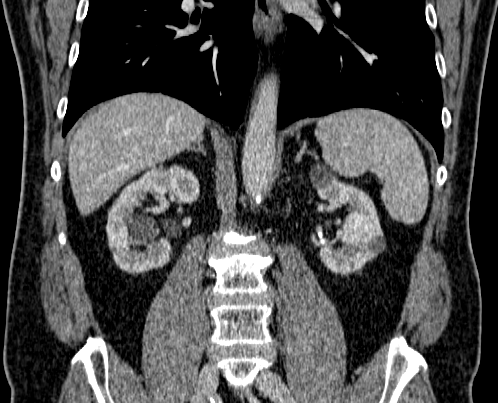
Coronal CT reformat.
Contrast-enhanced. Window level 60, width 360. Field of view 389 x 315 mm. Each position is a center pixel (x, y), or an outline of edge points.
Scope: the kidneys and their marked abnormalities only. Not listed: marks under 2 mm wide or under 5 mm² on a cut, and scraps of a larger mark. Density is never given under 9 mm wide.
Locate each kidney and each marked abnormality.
Right kidney tissue: outline (173, 165) (184, 167) (194, 175) (199, 182) (199, 192) (197, 198) (188, 204) (177, 198) (172, 192) (165, 192) (163, 194) (152, 194) (146, 198) (133, 211) (130, 218) (137, 218) (134, 223) (130, 224) (130, 230) (128, 232) (128, 233) (131, 236) (146, 244) (148, 244) (150, 242) (166, 242) (170, 244) (171, 257) (165, 263) (162, 263) (161, 265) (155, 267) (150, 271) (143, 271) (141, 273) (132, 273) (130, 271) (125, 271) (116, 263) (112, 256) (112, 252) (115, 251) (116, 249) (110, 248) (106, 236) (107, 221) (109, 213) (111, 211) (111, 207) (121, 192) (123, 192) (127, 186) (141, 177) (149, 169) (156, 169) (157, 167) (171, 167). Left kidney tissue: outline (334, 177) (349, 182) (356, 188) (364, 192) (370, 198) (377, 211) (377, 216) (384, 235) (374, 236) (367, 244) (368, 252) (376, 253) (376, 257) (370, 263) (368, 263) (359, 273) (351, 273) (346, 276) (332, 273) (326, 267) (323, 260) (320, 257) (323, 244) (340, 246) (343, 243) (343, 227) (345, 219) (352, 212) (352, 211) (347, 206) (343, 205) (336, 207) (331, 205) (319, 194) (318, 189) (328, 188) (331, 185).
Right renal lesion, at center (114, 250); seen only at its margin on this cut. 2.4 x 1.9 cm lesion of the right kidney, at center (143, 229); about 15 HU inside, hypodense to the adjacent parenchyma (65 HU). The left kidney has a lesion of 2.2 x 1.9 cm, medial upper pole, at center (322, 174); average density 10 HU, hypodense to the adjacent parenchyma (85 HU). 1.7 x 1.5 cm lesion of the left kidney, lateral part, at center (377, 244); mean about 25 HU, lower than the kidney tissue beside it (about 110 HU).